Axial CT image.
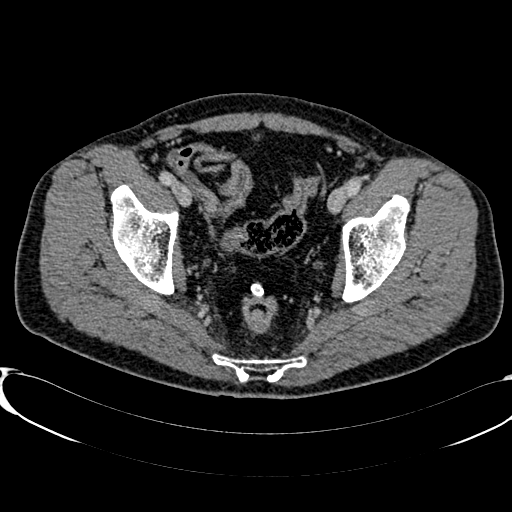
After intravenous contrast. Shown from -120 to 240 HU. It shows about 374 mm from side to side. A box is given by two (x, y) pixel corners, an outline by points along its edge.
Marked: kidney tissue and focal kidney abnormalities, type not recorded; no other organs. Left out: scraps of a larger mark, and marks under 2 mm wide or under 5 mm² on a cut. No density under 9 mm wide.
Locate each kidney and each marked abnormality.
No kidney is on this slice, which lies about 16 cm below the level of the kidneys.